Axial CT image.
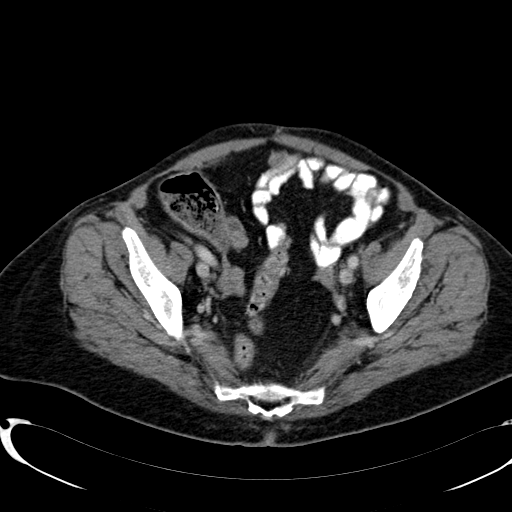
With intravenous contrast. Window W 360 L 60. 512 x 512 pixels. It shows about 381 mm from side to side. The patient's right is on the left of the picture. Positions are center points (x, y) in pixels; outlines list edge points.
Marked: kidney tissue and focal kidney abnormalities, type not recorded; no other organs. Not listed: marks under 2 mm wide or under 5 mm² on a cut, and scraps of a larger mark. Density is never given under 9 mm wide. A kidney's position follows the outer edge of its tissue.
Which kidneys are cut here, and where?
The slice lies below the level of the kidneys, by roughly 10 cm; no kidney tissue is cut.
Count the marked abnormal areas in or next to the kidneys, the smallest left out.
None.